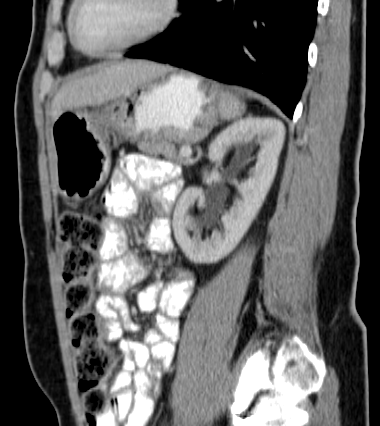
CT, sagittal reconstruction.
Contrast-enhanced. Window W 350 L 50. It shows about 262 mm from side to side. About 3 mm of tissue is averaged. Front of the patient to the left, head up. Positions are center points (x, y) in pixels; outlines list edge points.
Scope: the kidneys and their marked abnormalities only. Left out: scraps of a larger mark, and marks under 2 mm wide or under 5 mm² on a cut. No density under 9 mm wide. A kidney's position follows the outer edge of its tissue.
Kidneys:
Left kidney tissue: outline (254, 117) (275, 118) (280, 120) (281, 123) (284, 125) (285, 136) (272, 184) (268, 189) (265, 199) (255, 215) (251, 225) (240, 239) (235, 248) (216, 262) (193, 263) (185, 255) (176, 241) (172, 228) (172, 218) (175, 207) (180, 198) (189, 187) (198, 188) (200, 190) (199, 196) (189, 211) (194, 218) (196, 226) (188, 231) (188, 233) (192, 237) (199, 234) (201, 236) (202, 241) (207, 241) (212, 238) (213, 231) (220, 231) (224, 229) (222, 215) (228, 212) (231, 207) (236, 206) (241, 201) (241, 183) (244, 179) (249, 178) (251, 173) (255, 169) (262, 147) (250, 141) (243, 141) (238, 144) (234, 144) (231, 149) (228, 150) (219, 161) (214, 161) (209, 156) (210, 144) (221, 133) (232, 125) (242, 120).